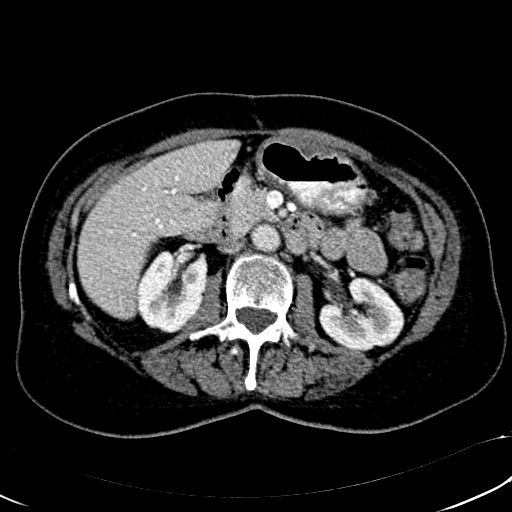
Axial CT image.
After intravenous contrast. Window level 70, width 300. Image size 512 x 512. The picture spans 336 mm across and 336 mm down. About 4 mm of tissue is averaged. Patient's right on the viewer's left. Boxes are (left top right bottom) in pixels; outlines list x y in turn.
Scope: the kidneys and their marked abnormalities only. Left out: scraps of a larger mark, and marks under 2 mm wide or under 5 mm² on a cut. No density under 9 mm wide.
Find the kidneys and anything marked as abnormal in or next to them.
Right kidney tissue: (136 249 209 335), at the level of its mid portion. The left renal parenchyma is at (318 276 406 352), at the level of its mid portion.
No focal abnormality is recorded in either kidney on this cut.